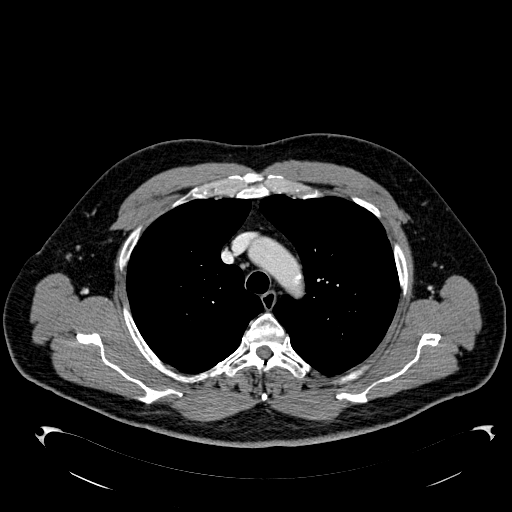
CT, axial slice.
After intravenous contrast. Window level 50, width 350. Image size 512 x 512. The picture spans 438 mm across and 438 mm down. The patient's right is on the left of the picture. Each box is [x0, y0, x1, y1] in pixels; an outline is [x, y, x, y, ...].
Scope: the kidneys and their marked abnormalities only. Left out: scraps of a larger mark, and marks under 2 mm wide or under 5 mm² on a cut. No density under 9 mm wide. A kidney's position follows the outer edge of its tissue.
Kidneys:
This slice is about 22 cm above the level of the kidneys and shows no kidney.